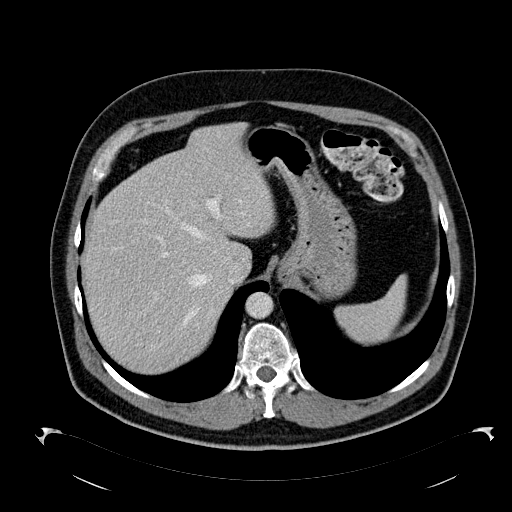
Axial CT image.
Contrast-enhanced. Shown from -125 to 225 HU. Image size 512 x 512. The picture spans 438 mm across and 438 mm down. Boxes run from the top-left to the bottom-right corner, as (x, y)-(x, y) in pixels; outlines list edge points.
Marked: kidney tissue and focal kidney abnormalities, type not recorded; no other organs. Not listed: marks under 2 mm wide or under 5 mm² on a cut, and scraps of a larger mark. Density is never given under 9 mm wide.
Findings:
No kidney is on this slice, which lies about 4 cm above the level of the kidneys.